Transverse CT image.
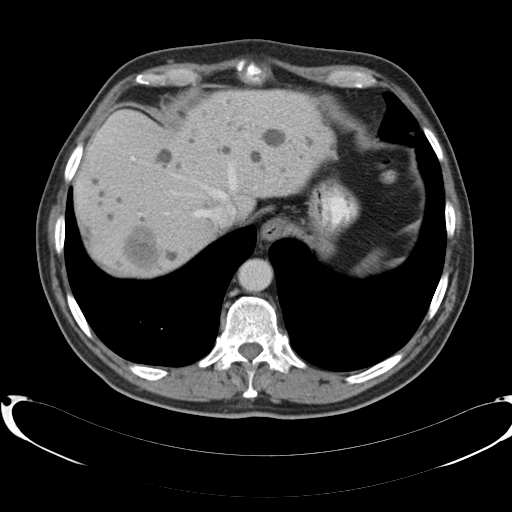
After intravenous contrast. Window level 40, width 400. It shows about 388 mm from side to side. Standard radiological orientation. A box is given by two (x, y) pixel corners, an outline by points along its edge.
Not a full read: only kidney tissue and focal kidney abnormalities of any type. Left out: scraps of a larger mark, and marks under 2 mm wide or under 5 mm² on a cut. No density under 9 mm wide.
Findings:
This slice is roughly 6 cm above the level of the kidneys and shows no kidney.